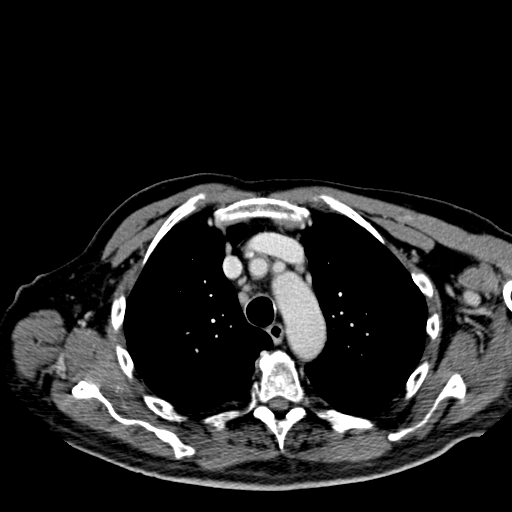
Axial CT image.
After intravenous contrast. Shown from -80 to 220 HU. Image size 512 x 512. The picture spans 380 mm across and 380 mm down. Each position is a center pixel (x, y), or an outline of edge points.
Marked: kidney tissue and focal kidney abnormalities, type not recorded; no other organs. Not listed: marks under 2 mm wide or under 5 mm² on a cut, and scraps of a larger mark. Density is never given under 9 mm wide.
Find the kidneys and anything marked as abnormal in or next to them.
The slice lies above the level of the kidney, by about 21 cm; no kidney tissue is cut.